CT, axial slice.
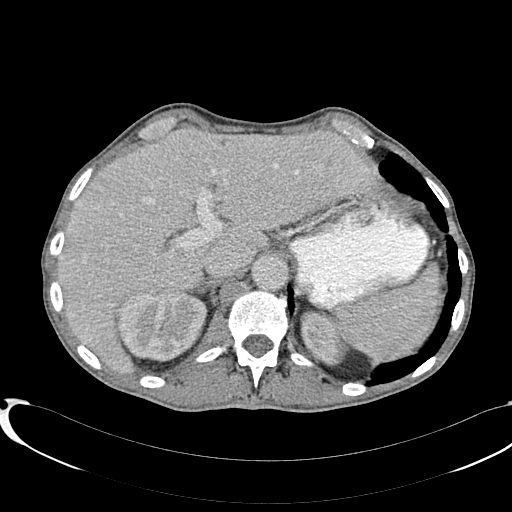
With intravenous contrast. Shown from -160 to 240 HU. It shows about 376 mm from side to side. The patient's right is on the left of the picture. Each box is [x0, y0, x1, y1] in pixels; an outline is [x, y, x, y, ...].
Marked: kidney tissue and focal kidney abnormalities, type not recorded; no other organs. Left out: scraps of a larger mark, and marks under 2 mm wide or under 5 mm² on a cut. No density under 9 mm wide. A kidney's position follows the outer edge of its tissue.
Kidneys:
Right kidney [116, 291, 209, 363]. The left renal parenchyma is at [299, 310, 346, 366]; the slice crosses its upper pole.
No focal abnormality is marked in either kidney on this image.